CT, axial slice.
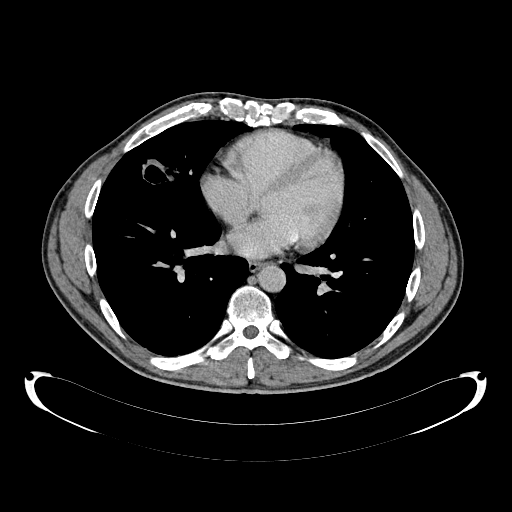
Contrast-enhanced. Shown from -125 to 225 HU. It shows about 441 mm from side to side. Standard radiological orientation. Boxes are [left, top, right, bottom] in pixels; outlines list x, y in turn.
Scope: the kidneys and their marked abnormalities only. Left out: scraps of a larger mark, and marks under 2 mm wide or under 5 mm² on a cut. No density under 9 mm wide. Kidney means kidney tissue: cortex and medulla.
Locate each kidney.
This slice is about 11 cm above the level of the kidneys and shows no kidney.
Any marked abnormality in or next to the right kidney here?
No.
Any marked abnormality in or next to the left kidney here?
No.